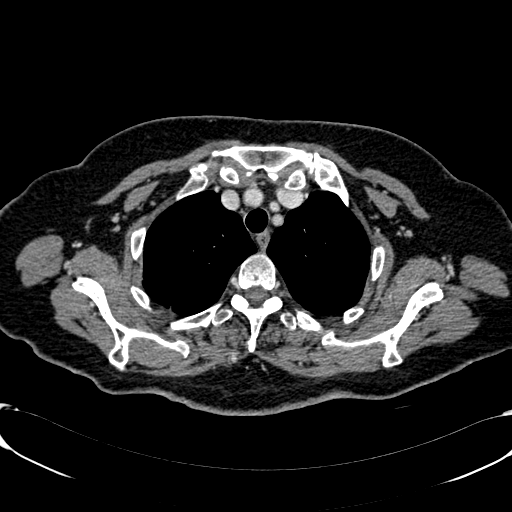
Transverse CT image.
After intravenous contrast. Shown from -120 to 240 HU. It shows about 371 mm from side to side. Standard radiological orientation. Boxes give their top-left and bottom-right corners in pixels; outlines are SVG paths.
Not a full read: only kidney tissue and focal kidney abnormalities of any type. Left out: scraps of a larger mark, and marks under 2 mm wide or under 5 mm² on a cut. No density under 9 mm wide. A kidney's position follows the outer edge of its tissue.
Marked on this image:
No kidney is on this slice, which lies roughly 20 cm above the level of the kidneys.